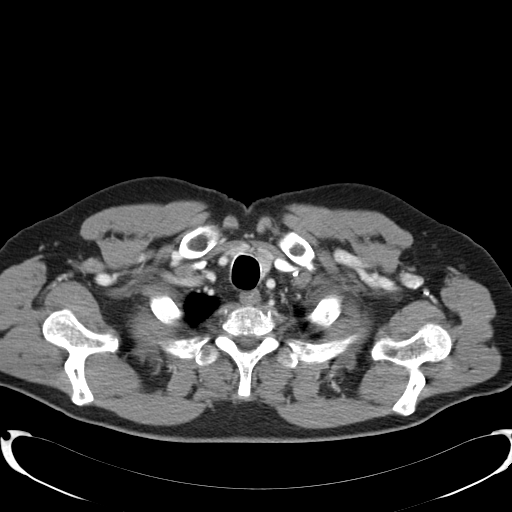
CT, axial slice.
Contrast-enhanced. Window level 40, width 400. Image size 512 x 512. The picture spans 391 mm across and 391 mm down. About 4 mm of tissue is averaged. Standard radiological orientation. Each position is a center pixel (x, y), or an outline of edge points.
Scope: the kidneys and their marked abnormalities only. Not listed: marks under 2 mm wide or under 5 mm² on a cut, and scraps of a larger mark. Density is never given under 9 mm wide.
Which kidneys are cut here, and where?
The slice lies above the level of the kidney, by about 30 cm; no kidney tissue is cut.
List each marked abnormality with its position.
None.